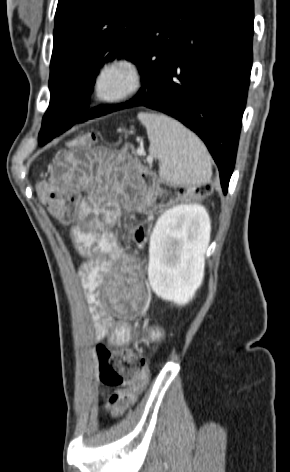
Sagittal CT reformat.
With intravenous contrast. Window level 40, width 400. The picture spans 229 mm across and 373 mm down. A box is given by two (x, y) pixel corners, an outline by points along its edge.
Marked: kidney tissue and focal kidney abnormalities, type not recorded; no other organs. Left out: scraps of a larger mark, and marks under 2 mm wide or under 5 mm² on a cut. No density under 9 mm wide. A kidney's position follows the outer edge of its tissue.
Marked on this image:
Left kidney (146, 203)-(212, 305).
No focal abnormality is marked in the left kidney on this image.